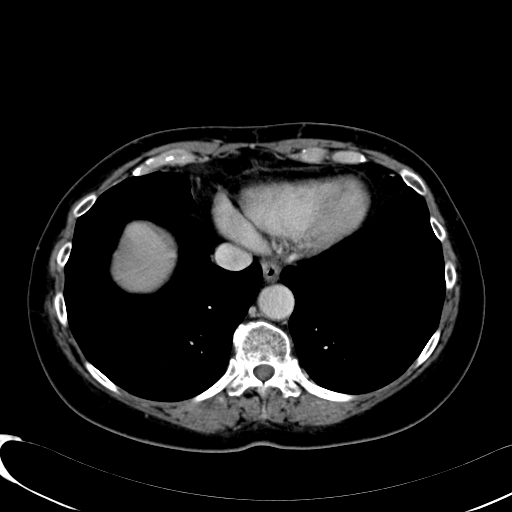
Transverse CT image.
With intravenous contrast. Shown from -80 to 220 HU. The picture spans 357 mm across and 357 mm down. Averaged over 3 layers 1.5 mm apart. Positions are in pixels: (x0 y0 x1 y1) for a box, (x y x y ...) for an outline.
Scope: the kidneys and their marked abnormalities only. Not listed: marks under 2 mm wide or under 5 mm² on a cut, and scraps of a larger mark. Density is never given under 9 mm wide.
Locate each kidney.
No kidney is on this slice, which lies roughly 5 cm above the level of the kidneys.
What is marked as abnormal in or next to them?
None.